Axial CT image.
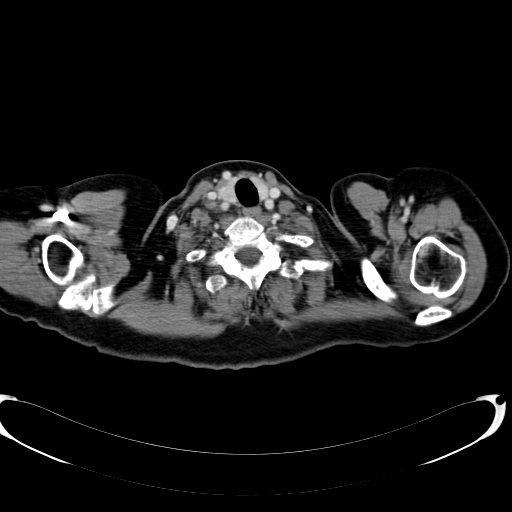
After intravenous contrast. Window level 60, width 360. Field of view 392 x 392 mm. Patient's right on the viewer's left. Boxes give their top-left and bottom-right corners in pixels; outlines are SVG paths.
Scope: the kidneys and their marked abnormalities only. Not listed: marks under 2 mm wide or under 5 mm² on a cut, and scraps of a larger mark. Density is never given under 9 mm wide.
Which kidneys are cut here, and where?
The slice lies above the level of the kidneys, by about 27 cm; no kidney tissue is cut.
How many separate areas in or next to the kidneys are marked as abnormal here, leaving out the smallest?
None.